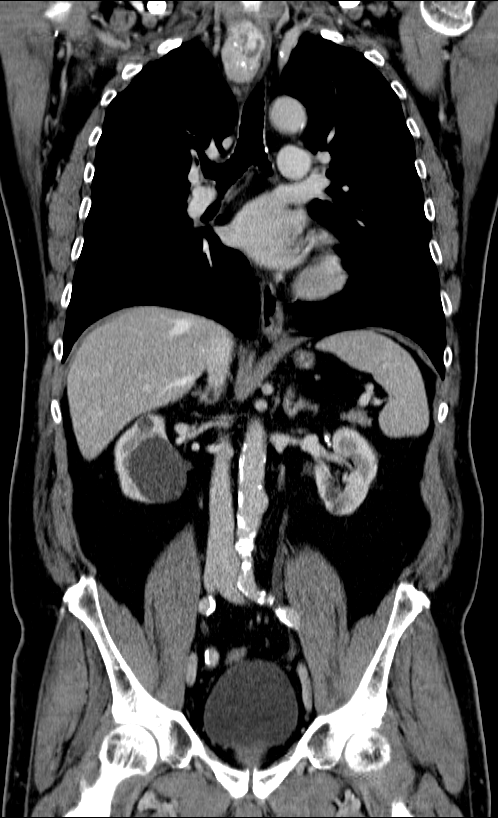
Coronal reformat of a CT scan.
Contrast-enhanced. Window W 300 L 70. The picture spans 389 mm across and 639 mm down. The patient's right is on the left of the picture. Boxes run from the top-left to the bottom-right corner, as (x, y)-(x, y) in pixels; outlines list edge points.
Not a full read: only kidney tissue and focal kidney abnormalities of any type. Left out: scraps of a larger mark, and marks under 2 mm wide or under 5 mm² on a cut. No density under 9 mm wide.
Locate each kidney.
Right kidney tissue: outline (152, 416) (161, 418) (168, 440) (160, 436) (152, 436) (131, 451) (129, 453) (128, 458) (129, 477) (136, 482) (141, 493) (147, 499) (147, 503) (143, 503) (133, 499) (124, 492) (115, 464) (115, 447) (121, 436) (135, 424) (142, 432) (151, 431) (154, 425) (153, 420) (151, 418). Left kidney tissue: outline (341, 428) (354, 430) (363, 436) (375, 452) (377, 460) (375, 478) (368, 491) (366, 498) (362, 505) (360, 505) (358, 509) (349, 516) (342, 516) (340, 513) (340, 510) (344, 507) (344, 505) (342, 503) (334, 503) (330, 509) (326, 508) (325, 504) (321, 499) (316, 483) (316, 469) (319, 465) (322, 465) (327, 470) (327, 474) (331, 481) (341, 491) (342, 491) (344, 488) (344, 480) (347, 475) (350, 464) (346, 460) (340, 460) (335, 457) (332, 448) (332, 438) (334, 434).
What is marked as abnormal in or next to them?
- The right kidney has a focal abnormality of 54 x 48 mm, medial part, outline (150, 436) (162, 436) (168, 440) (184, 459) (187, 472) (187, 482) (182, 495) (177, 500) (163, 505) (148, 505) (147, 501) (141, 494) (136, 483) (129, 478) (129, 452); attenuation near 10 HU, close to water in density, lower than the kidney tissue beside it (about 105 HU).
- 14 x 13 mm focal abnormality of the right kidney, at (135, 414)-(155, 433); attenuation near 25 HU, lower than the kidney tissue beside it (about 100 HU).
- The left kidney has a focal abnormality of 11 x 10 mm, medial lower pole, at (325, 487)-(339, 502); attenuation near 20 HU, darker than the nearby kidney tissue (about 85 HU).
- The left kidney has a focal abnormality of 13 x 11 mm, lower pole, at (329, 502)-(345, 517); attenuation near 25 HU, lower than the kidney tissue beside it (about 90 HU).